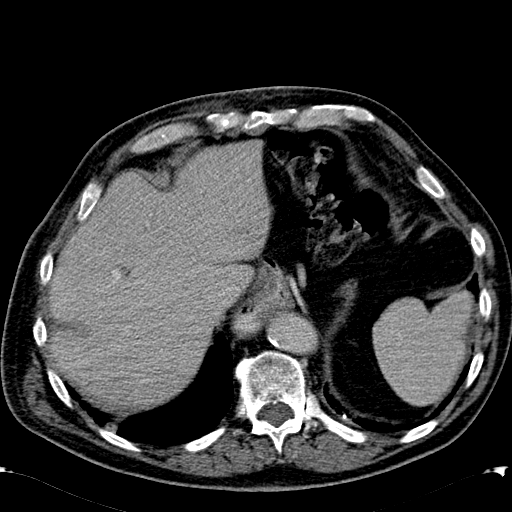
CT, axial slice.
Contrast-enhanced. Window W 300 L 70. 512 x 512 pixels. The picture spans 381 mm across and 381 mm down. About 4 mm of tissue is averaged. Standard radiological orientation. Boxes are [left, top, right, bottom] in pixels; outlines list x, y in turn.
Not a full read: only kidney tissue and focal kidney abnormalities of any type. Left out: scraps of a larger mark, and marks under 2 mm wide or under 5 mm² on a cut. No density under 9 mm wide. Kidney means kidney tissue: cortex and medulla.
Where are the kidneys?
The slice lies above the level of the kidneys, by about 3 cm; no kidney tissue is cut.
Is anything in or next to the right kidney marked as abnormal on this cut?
No.
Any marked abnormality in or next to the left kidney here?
No.